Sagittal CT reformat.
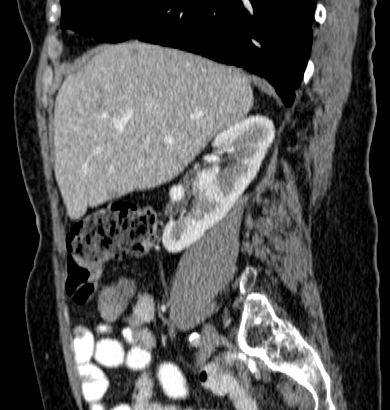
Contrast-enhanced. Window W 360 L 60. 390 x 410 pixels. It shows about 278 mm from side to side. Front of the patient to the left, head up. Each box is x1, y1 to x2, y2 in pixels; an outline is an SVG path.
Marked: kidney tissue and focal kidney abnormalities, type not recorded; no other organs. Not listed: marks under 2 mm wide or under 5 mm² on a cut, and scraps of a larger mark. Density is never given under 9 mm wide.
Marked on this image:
The right renal parenchyma is at x1=161 y1=114 x2=277 y2=254.
| Finding and side | Description | Size on this cut | Attenuation | Position |
|---|---|---|---|---|
| focal lesion, right kidney | smaller than 5 mm in this plane | - | - | x1=174 y1=233 x2=182 y2=241 |